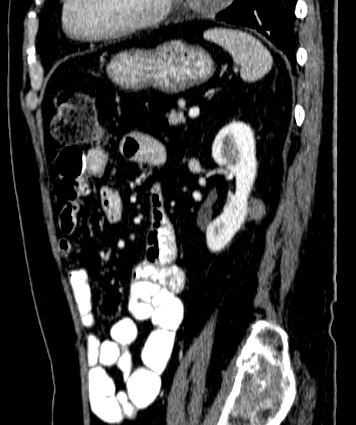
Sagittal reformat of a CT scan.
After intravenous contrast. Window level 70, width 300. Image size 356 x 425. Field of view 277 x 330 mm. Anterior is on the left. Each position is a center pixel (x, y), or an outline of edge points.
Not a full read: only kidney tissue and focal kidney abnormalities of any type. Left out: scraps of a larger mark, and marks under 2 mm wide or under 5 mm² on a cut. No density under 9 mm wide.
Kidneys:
Left kidney tissue: outline (231, 122) (248, 123) (255, 132) (255, 155) (257, 162) (257, 176) (253, 182) (253, 187) (250, 189) (250, 192) (248, 194) (248, 206) (246, 211) (247, 214) (245, 217) (244, 224) (240, 227) (232, 241) (223, 249) (214, 253) (210, 249) (206, 241) (206, 232) (209, 225) (208, 223) (214, 220) (223, 211) (223, 207) (227, 203) (229, 197) (236, 188) (236, 179) (233, 172) (230, 172) (222, 166) (216, 164) (212, 158) (211, 149) (217, 136) (217, 133) (226, 124).
The left kidney has a lesion of 19 x 16 mm, posterior part, at center (255, 209); mean about 60 HU, hypodense to the adjacent parenchyma (185 HU).